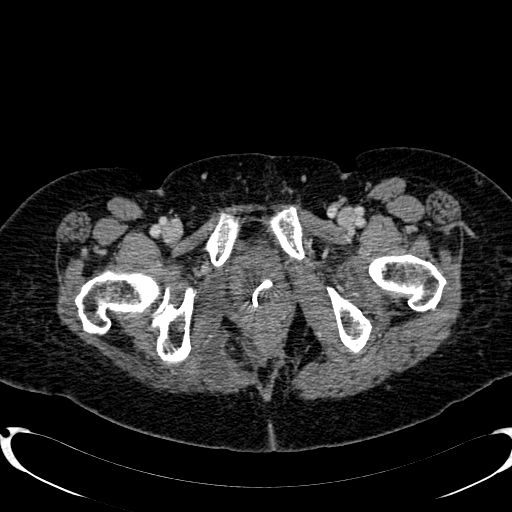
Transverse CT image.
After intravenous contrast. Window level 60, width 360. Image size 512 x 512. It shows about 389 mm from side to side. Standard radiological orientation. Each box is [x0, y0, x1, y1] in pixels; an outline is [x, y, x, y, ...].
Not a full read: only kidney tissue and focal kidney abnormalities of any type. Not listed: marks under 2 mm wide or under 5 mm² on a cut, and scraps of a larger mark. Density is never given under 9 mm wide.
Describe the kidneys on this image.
No kidney is on this slice, which lies roughly 20 cm below the level of the kidneys.